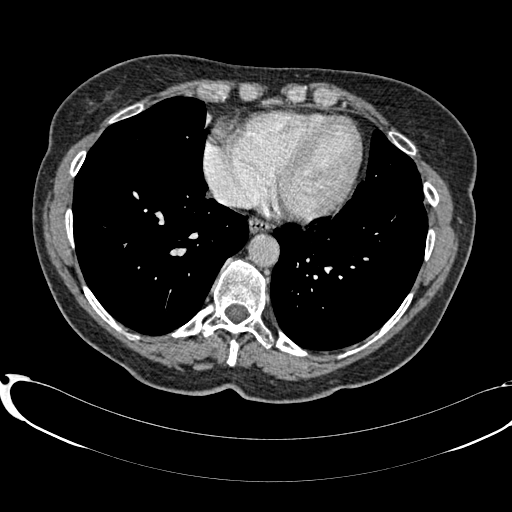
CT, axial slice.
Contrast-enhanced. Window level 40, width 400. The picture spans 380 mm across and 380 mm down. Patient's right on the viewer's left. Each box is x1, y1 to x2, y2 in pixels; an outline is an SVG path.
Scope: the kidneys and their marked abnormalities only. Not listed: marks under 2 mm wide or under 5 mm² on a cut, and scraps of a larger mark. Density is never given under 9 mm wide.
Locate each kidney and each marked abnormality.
No kidney is on this slice, which lies roughly 9 cm above the level of the kidneys.